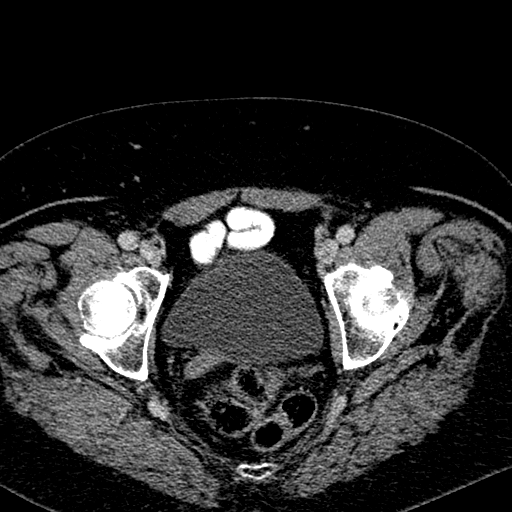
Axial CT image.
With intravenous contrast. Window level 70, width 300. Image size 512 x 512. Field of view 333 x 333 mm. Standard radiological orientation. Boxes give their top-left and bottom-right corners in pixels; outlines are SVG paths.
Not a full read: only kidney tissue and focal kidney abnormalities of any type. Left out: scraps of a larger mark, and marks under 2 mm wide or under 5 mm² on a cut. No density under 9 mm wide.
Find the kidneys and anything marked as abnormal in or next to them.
This slice is about 14 cm below the level of the kidneys and shows no kidney.